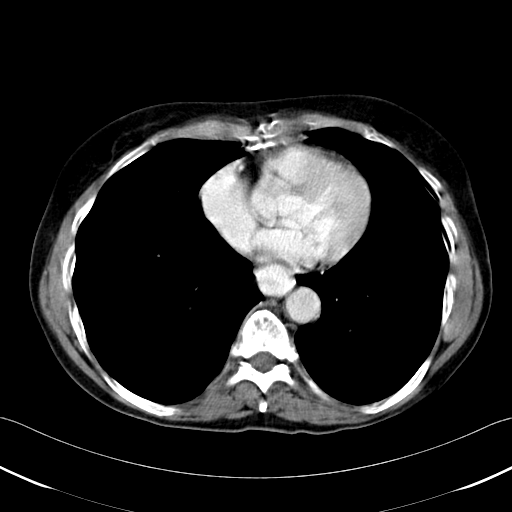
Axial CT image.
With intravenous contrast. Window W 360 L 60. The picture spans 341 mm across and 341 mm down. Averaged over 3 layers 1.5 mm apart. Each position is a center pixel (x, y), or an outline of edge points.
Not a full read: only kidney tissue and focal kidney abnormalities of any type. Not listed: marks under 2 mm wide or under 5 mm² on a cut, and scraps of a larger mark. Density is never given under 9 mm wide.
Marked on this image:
No kidney is on this slice, which lies roughly 6 cm above the level of the kidneys.